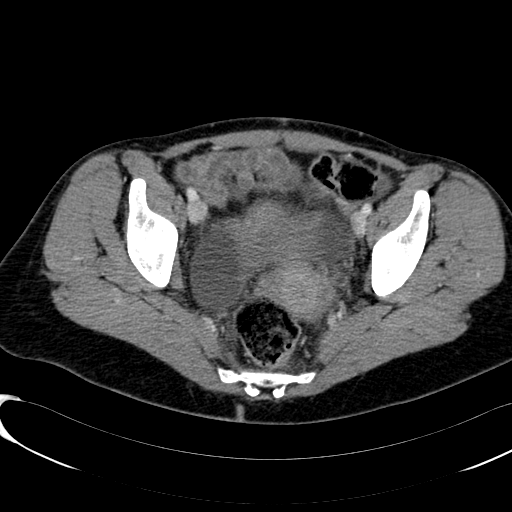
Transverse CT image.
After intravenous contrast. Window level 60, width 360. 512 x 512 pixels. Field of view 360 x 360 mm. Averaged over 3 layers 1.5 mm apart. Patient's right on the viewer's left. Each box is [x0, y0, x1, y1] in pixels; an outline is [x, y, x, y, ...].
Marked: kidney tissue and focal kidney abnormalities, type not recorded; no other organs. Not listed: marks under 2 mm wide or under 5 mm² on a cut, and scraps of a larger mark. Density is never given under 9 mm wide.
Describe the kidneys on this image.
This slice is roughly 12 cm below the level of the kidneys and shows no kidney.